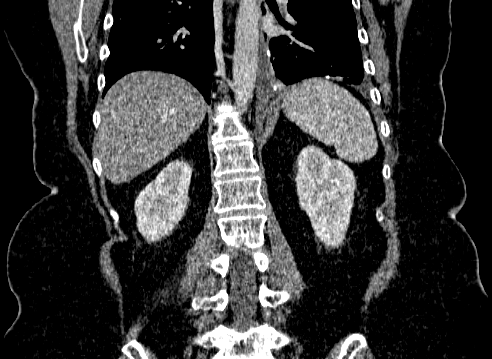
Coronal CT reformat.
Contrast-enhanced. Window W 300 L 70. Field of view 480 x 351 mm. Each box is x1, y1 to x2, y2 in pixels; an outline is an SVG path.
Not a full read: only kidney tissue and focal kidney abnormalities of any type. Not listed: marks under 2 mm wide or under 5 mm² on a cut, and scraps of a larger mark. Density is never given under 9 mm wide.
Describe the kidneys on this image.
The right renal parenchyma is at x1=134 y1=158 x2=193 y2=242. Left kidney x1=293 y1=144 x2=357 y2=246.
No focal abnormality is recorded in either kidney on this cut.